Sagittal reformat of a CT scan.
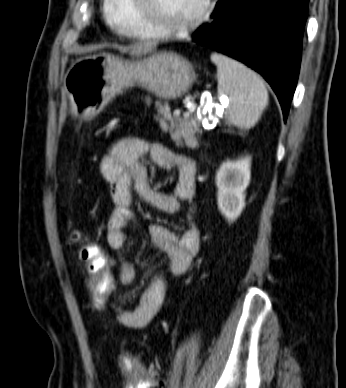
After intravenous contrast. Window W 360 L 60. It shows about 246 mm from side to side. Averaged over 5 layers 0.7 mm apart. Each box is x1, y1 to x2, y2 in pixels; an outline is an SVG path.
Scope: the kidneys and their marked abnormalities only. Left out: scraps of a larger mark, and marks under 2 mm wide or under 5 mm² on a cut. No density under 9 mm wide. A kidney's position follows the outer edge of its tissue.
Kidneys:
Left kidney tissue: outline M247 156L251 158V166L250 179L244 198L245 207L235 220L229 221L218 206L219 190L217 187V172L222 167V164L224 162Z.
No focal lesion is recorded in the left kidney on this cut.